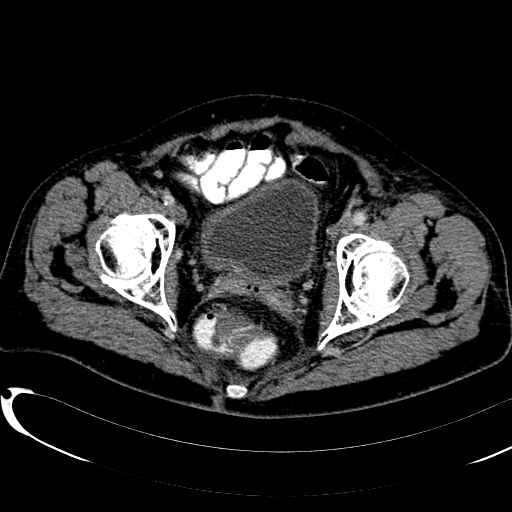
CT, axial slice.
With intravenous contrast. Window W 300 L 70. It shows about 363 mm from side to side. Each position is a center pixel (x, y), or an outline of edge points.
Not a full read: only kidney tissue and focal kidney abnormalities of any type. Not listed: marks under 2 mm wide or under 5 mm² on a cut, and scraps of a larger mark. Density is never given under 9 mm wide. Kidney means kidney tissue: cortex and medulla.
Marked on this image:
No kidney is on this slice, which lies about 11 cm below the level of the kidneys.